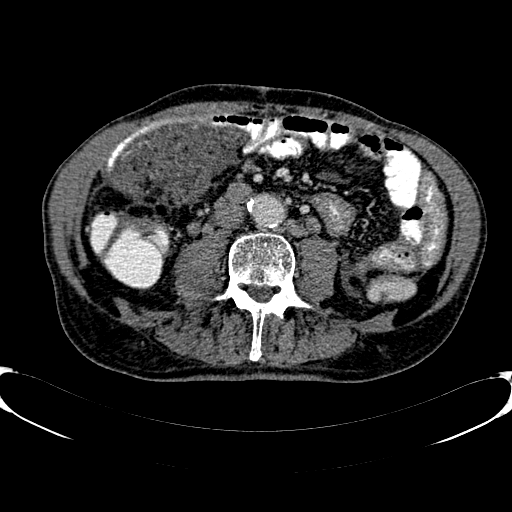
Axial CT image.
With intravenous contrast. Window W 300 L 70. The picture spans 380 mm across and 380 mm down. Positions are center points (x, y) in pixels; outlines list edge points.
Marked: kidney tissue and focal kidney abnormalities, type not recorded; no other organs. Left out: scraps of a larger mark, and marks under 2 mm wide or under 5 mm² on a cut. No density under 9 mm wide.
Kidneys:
The slice lies below the level of the kidneys, by about 3 cm; no kidney tissue is cut.